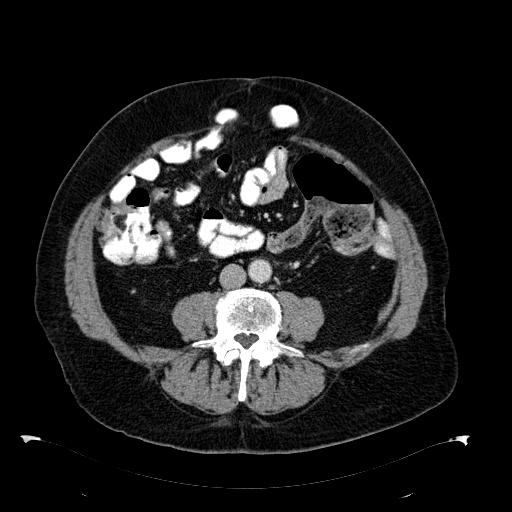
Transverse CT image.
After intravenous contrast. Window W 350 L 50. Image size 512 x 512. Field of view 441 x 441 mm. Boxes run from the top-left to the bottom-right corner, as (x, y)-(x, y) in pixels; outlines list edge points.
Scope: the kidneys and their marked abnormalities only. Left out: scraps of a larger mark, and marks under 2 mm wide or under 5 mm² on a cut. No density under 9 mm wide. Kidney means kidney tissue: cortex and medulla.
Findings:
The slice lies below the level of the kidneys, by about 3 cm; no kidney tissue is cut.